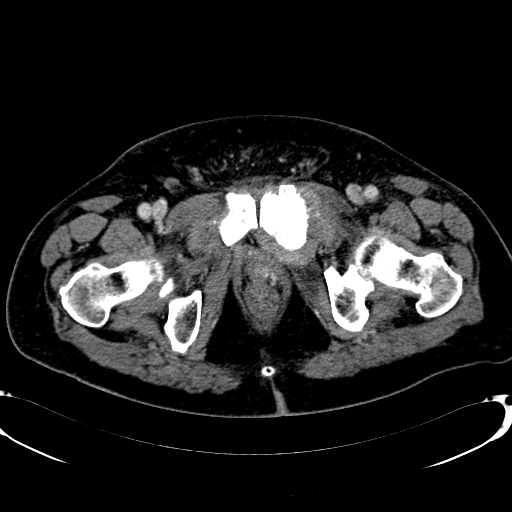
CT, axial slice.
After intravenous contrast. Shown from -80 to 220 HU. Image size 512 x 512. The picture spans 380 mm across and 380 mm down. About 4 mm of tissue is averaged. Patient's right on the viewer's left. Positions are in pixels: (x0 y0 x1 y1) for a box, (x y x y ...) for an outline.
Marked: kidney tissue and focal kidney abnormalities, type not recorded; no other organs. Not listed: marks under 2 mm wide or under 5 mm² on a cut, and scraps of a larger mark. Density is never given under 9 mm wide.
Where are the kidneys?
This slice is about 20 cm below the level of the kidneys and shows no kidney.
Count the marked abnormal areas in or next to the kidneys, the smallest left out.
None.